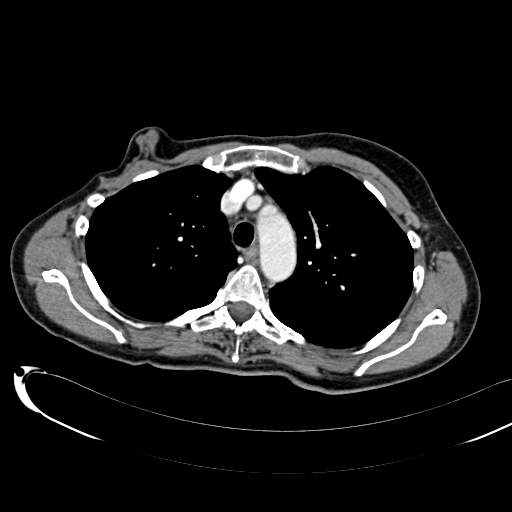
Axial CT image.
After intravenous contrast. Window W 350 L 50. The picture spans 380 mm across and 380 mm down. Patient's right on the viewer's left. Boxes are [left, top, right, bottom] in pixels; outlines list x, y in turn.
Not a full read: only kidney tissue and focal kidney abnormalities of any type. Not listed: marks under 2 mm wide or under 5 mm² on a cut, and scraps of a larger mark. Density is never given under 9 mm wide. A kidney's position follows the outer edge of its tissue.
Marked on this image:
The slice lies above the level of the kidneys, by roughly 17 cm; no kidney tissue is cut.